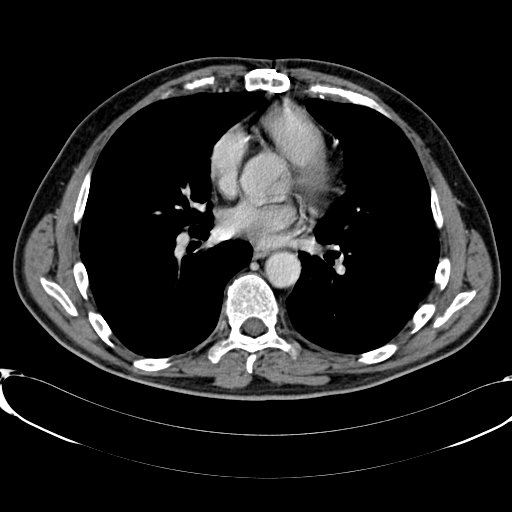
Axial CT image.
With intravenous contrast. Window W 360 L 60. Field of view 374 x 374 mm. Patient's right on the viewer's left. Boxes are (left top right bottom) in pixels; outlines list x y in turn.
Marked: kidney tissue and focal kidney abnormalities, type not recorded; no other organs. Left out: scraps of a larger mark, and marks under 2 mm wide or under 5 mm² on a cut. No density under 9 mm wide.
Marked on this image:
No kidney is on this slice, which lies about 11 cm above the level of the kidneys.